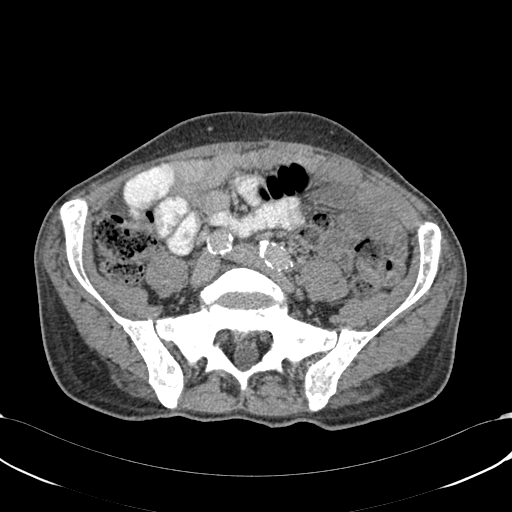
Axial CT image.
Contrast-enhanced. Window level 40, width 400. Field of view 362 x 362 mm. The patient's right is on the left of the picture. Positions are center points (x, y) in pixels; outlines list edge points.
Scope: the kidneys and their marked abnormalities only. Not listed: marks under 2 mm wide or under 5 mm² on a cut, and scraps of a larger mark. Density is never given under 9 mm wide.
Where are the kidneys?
This slice is roughly 5 cm below the level of the kidneys and shows no kidney.
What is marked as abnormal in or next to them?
None.